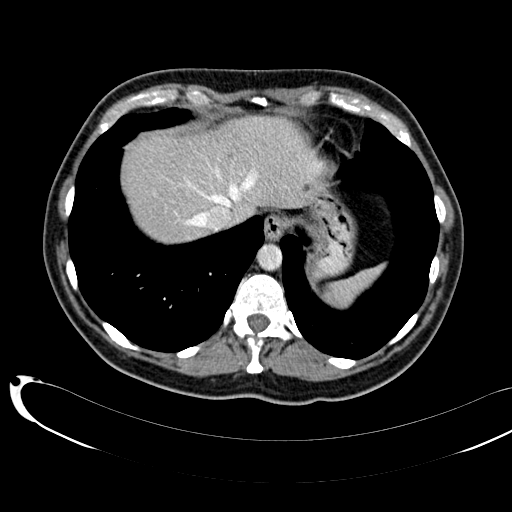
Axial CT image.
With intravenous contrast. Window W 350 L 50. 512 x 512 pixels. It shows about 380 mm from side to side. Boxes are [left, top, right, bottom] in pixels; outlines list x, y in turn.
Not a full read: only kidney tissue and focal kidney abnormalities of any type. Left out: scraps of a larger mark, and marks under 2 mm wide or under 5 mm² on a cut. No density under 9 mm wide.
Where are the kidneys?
The slice lies above the level of the kidneys, by roughly 3 cm; no kidney tissue is cut.
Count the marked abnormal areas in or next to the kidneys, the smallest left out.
None.